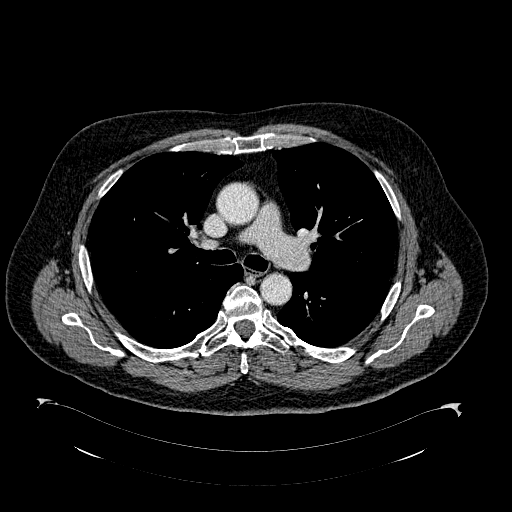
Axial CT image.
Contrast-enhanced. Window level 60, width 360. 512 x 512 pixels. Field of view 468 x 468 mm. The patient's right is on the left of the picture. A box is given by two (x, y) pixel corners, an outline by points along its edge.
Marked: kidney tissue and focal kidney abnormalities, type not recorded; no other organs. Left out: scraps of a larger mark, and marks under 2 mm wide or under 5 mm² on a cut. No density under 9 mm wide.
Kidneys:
No kidney is on this slice, which lies roughly 16 cm above the level of the kidneys.